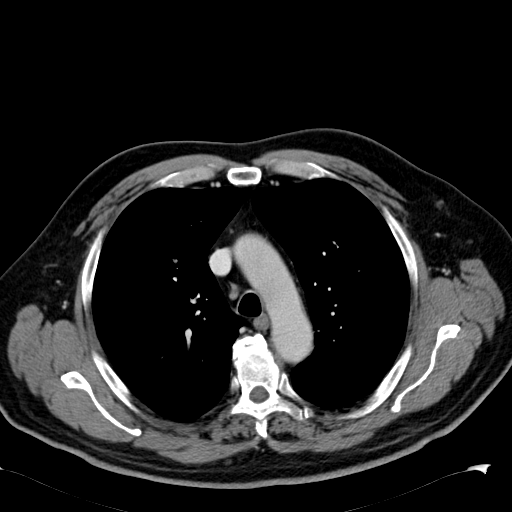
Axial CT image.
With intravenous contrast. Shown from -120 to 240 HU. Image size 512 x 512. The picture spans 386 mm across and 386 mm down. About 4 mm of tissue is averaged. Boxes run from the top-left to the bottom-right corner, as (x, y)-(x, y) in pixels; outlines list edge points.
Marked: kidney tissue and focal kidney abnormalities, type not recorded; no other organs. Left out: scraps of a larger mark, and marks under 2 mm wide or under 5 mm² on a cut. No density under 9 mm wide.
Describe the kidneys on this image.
No kidney is on this slice, which lies about 23 cm above the level of the kidney.